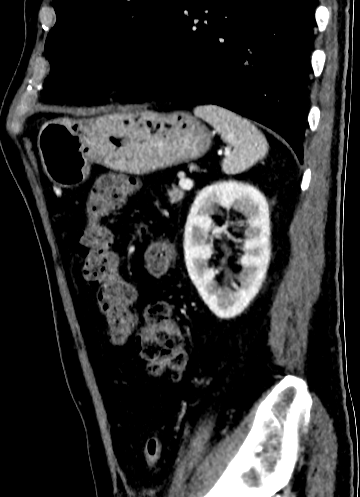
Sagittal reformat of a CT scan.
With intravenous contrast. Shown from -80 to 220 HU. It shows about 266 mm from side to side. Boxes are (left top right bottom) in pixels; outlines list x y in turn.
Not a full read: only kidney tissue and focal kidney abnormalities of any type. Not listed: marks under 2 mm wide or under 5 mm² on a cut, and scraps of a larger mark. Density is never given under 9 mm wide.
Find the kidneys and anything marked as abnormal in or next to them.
The left renal parenchyma is at (181 178 272 321).
The left kidney shows no marked abnormality here.